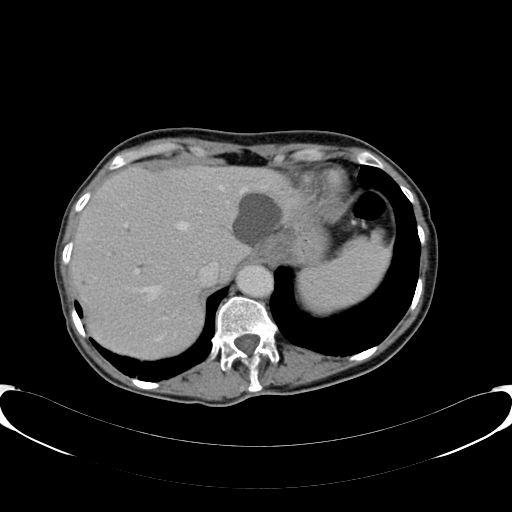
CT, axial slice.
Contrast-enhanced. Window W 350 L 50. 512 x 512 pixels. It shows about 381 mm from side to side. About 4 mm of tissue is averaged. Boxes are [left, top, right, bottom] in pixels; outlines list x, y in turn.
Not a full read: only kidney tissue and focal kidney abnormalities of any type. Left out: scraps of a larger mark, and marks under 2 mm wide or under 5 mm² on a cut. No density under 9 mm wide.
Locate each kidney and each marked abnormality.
This slice is less than 3 cm above the level of the kidneys and shows no kidney.